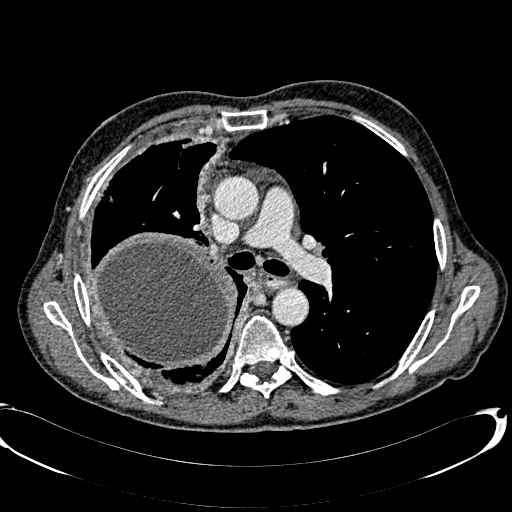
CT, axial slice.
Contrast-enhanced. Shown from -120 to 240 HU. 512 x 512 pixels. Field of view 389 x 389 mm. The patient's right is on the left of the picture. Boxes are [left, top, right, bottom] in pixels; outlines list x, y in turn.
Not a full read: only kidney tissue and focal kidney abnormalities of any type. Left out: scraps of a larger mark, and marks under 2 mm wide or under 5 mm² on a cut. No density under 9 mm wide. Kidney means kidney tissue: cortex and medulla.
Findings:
The slice lies above the level of the kidney, by about 16 cm; no kidney tissue is cut.